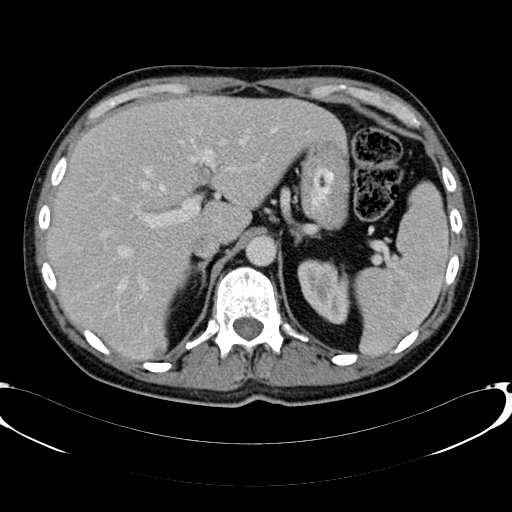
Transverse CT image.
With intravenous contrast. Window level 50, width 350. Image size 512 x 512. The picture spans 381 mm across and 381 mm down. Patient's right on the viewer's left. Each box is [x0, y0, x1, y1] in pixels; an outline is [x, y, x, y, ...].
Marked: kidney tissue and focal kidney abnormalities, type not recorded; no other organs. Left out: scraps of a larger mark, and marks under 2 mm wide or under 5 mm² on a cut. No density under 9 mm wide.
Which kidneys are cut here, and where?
No right kidney on this image. Left kidney [296, 259, 351, 326], cut through its upper pole.
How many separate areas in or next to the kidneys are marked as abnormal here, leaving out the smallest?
None.
No focal lesion is recorded in the left kidney on this cut.